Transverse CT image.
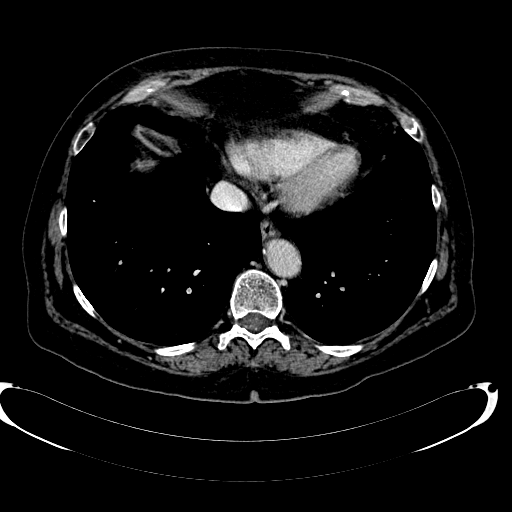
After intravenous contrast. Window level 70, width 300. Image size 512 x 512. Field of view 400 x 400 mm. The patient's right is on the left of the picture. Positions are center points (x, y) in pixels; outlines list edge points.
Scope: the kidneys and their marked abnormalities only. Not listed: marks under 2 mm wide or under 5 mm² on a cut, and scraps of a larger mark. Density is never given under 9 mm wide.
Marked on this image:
No kidney is on this slice, which lies roughly 7 cm above the level of the kidneys.